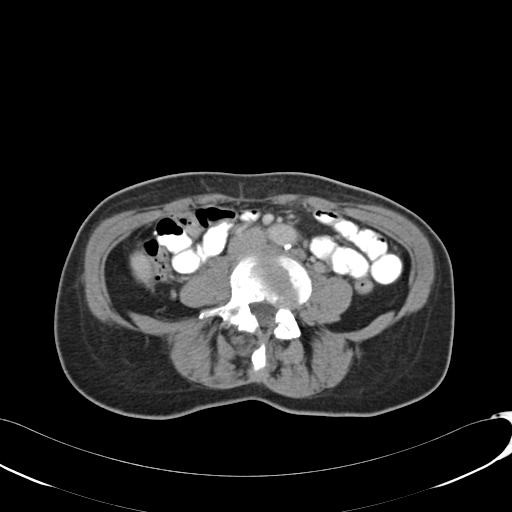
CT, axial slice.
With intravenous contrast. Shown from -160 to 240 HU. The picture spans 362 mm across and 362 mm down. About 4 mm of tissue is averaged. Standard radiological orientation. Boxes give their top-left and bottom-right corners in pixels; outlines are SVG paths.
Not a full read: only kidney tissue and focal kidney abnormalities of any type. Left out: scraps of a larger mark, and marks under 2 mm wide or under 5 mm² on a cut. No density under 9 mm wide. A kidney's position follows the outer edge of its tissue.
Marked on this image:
This slice is less than 3 cm below the level of the kidneys and shows no kidney.